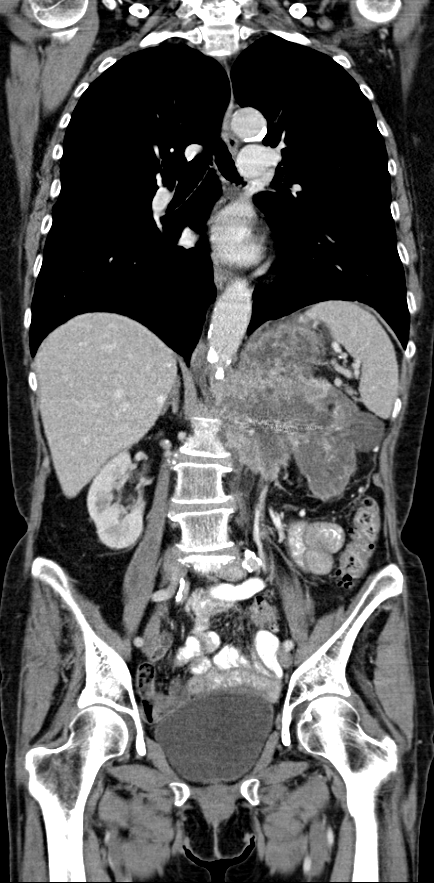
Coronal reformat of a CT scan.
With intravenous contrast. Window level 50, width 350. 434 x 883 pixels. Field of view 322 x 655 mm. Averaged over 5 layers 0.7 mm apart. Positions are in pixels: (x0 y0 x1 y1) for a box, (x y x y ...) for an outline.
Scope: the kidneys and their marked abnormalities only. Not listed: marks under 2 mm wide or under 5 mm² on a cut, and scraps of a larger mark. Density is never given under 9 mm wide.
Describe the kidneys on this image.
Right kidney tissue: outline (124 452 129 453 130 463 124 476 124 480 114 490 113 501 115 503 118 503 122 509 127 513 129 512 134 506 142 504 143 526 140 535 132 546 128 548 115 549 108 546 100 539 95 524 90 520 86 499 90 490 90 486 98 472 114 457). The left kidney is absent.
No focal abnormality is marked in the right kidney on this image.